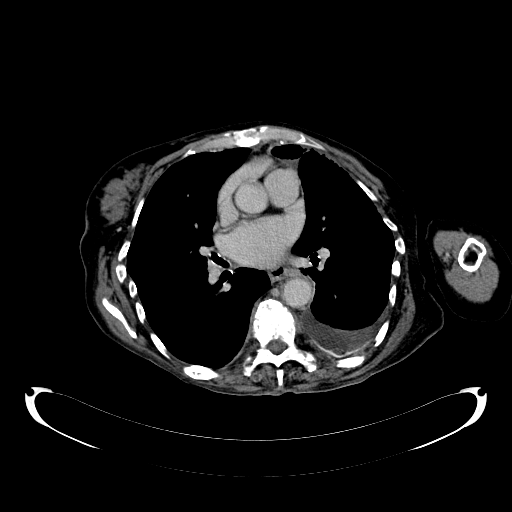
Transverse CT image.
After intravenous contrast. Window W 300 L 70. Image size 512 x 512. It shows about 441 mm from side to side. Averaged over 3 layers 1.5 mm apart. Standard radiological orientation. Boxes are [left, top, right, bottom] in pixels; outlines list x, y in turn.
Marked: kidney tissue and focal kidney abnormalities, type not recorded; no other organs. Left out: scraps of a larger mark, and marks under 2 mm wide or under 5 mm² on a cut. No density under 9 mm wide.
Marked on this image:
No kidney is on this slice, which lies roughly 9 cm above the level of the kidneys.